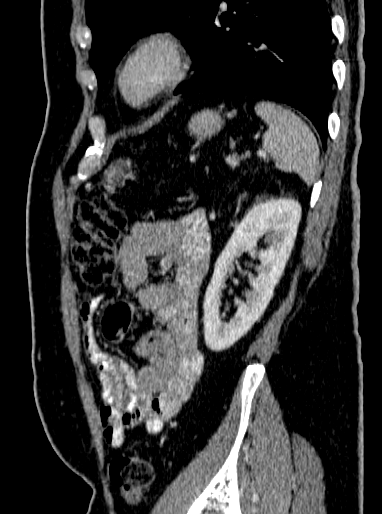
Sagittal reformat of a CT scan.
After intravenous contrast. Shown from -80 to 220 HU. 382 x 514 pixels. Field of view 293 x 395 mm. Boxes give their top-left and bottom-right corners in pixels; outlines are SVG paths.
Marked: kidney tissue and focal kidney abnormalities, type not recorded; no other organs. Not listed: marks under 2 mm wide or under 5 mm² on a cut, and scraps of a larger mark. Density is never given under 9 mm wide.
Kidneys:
Left kidney x1=201 y1=195 x2=304 y2=355.
No focal abnormality is marked in the left kidney on this image.